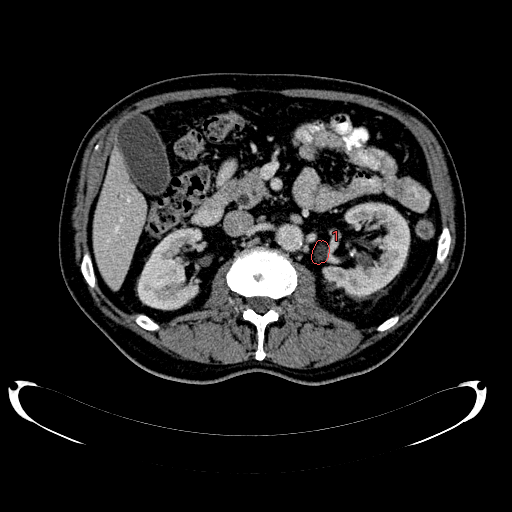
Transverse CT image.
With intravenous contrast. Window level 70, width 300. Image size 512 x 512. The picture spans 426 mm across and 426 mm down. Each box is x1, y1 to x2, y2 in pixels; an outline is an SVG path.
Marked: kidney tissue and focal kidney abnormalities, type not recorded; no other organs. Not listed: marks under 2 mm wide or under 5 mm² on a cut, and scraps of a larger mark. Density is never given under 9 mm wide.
Right kidney x1=136 y1=226 x2=204 y2=312, at the level of its interpolar region. Left kidney tissue: outline M370 203L386 204L395 209L403 217L407 227L410 230V244L408 247L405 261L399 273L388 284L368 296H351L341 287L330 282L326 278L324 269L335 266L343 269L353 270L356 267L357 262L362 263L366 269H369L374 266L373 260L379 259L383 252V242L388 231L385 225L380 220L374 218L354 224L349 223L346 220V214L349 210L362 204Z.
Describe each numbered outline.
1. Focal lesion of the left kidney, medial part, 18 mm, on this cut it lies apart from the kidney tissue, which it reaches on other slices; mean about -5 HU, close to water in density.
Marked but not outlined on the picture:
Left renal focal lesion, at x1=355 y1=251 x2=375 y2=270; seen only at its margin on this cut.
The left kidney has a focal lesion of 13 mm, at x1=360 y1=239 x2=375 y2=252; separate from the kidney tissue on this cut, joined to it elsewhere.